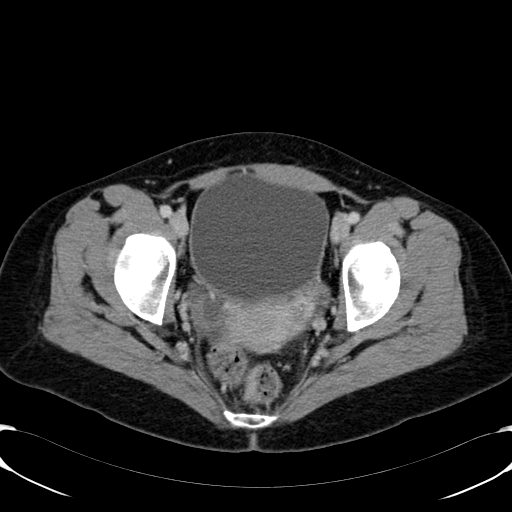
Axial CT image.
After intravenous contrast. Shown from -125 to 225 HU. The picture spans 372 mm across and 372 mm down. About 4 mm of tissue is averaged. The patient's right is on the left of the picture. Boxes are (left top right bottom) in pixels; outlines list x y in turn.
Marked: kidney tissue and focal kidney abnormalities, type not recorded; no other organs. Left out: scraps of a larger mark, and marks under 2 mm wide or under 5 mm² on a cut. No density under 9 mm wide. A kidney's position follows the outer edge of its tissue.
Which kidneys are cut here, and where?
The slice lies below the level of the kidneys, by about 13 cm; no kidney tissue is cut.
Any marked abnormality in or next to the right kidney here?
No.
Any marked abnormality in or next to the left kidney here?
No.